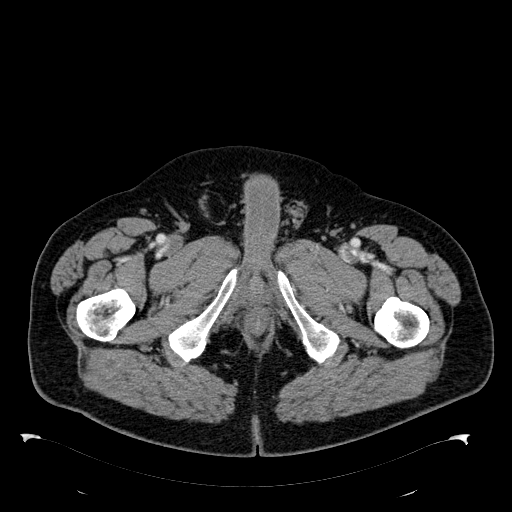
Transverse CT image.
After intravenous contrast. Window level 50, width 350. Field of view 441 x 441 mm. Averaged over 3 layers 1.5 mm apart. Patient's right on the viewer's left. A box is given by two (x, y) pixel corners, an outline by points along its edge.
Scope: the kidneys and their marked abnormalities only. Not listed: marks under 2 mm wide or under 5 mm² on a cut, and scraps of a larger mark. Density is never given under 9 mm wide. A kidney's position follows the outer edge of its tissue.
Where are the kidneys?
This slice is about 24 cm below the level of the kidneys and shows no kidney.
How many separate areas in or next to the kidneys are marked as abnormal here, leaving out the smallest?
None.